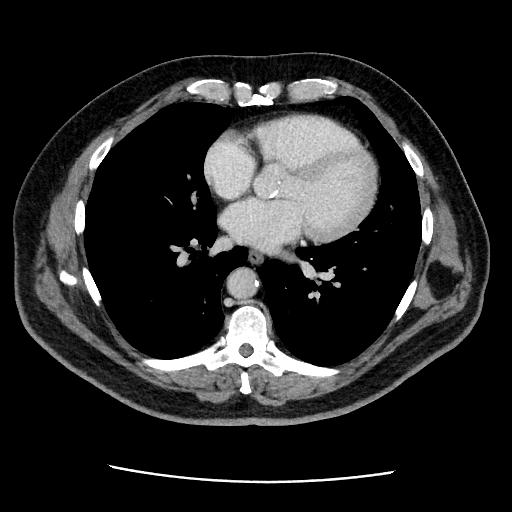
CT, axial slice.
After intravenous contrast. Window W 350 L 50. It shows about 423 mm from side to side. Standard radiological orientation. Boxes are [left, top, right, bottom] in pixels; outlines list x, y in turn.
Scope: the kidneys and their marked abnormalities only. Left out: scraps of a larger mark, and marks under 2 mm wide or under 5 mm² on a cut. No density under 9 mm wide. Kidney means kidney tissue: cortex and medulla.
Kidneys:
No kidney is on this slice, which lies roughly 11 cm above the level of the kidneys.